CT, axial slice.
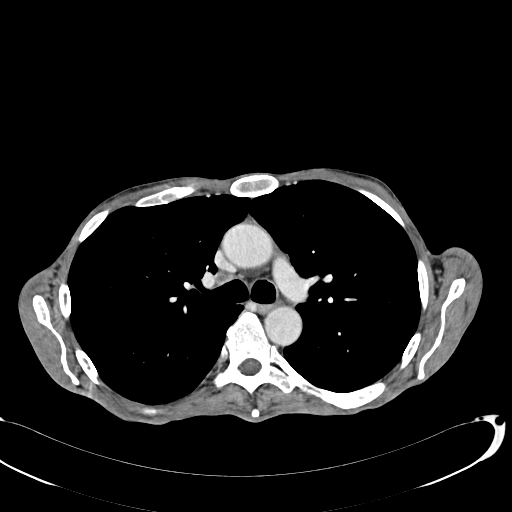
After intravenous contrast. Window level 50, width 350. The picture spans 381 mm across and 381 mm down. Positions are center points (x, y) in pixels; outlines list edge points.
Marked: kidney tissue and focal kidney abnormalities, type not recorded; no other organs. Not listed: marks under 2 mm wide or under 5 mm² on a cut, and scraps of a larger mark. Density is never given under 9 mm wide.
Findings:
No kidney is on this slice, which lies roughly 22 cm above the level of the kidney.